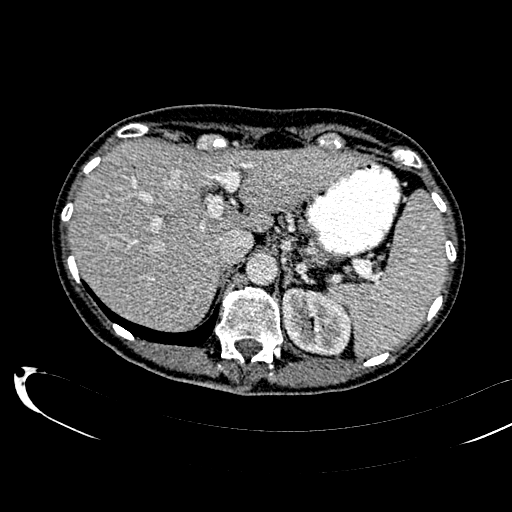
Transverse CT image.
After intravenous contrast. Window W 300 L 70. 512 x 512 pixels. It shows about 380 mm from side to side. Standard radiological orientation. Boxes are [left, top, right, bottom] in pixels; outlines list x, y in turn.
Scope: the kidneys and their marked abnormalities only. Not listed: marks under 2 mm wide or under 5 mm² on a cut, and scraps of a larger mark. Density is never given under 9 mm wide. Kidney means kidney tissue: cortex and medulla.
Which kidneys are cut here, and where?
No right kidney on this image. The left renal parenchyma is at [281, 286, 352, 358]; the slice crosses its upper pole.
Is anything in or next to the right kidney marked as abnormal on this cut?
No.
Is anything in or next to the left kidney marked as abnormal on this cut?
No. The left kidney shows no marked focal lesion here.